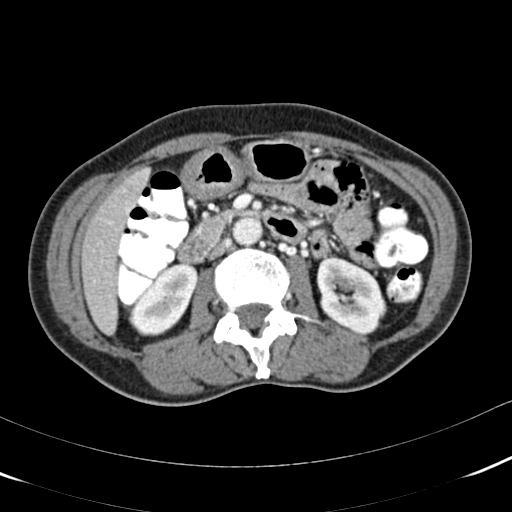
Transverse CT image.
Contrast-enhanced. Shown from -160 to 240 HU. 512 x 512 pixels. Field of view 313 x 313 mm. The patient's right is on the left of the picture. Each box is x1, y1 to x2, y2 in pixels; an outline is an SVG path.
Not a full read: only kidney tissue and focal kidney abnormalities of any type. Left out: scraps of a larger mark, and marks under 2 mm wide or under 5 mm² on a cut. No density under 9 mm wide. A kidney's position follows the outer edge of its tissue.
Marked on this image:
Right kidney x1=129 y1=263 x2=200 y2=337, at the level of its lower third. Left kidney tissue: x1=315 y1=255 x2=388 y2=337, at the level of its lower third.
No focal abnormality is marked in either kidney on this image.